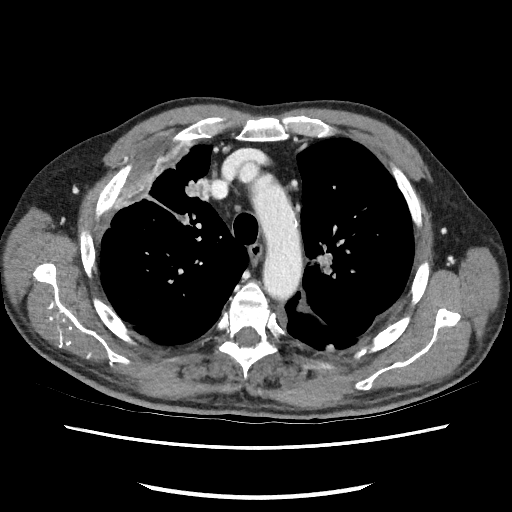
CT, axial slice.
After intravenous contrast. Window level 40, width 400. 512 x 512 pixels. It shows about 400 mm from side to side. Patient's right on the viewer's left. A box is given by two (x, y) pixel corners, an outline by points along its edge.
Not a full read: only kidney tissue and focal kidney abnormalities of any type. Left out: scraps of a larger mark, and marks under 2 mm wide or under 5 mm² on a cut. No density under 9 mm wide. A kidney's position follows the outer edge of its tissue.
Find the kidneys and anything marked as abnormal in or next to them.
This slice is about 18 cm above the level of the kidneys and shows no kidney.